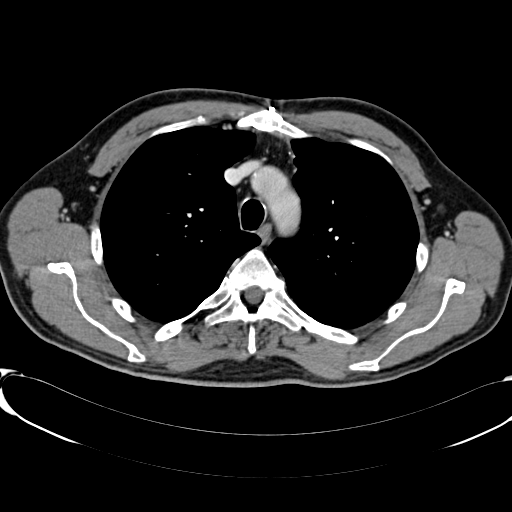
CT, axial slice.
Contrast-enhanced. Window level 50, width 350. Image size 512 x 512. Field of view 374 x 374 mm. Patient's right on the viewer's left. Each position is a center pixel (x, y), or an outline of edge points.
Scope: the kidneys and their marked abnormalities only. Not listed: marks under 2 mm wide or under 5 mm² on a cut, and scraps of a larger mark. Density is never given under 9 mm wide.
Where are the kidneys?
This slice is roughly 19 cm above the level of the kidneys and shows no kidney.
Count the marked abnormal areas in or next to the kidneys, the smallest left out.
None.